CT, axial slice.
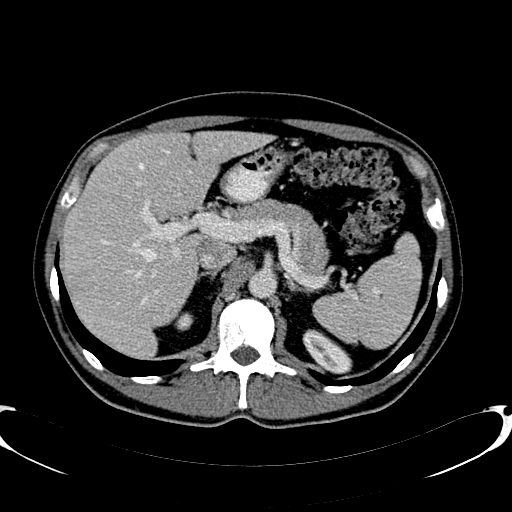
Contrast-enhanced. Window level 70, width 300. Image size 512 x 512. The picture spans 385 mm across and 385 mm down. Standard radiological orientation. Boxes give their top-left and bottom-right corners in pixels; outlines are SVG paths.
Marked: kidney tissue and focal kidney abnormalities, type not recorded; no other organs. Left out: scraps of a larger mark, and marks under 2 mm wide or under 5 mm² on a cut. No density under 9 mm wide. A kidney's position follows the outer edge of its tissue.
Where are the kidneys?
Right kidney tissue: outline M183 314H190L193 318V322L190 328L187 331H180L176 329L175 327V322Z, cut through its upper third. Left kidney tissue: outline M309 331L320 332L337 344L350 357L352 362L351 369L344 374H336L321 367L309 354L306 346L303 343V336Z, cut through its upper third.
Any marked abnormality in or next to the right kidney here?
No. No abnormality is recorded in the right kidney on this cut.
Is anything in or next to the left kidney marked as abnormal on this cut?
No. No abnormality is recorded in the left kidney on this cut.